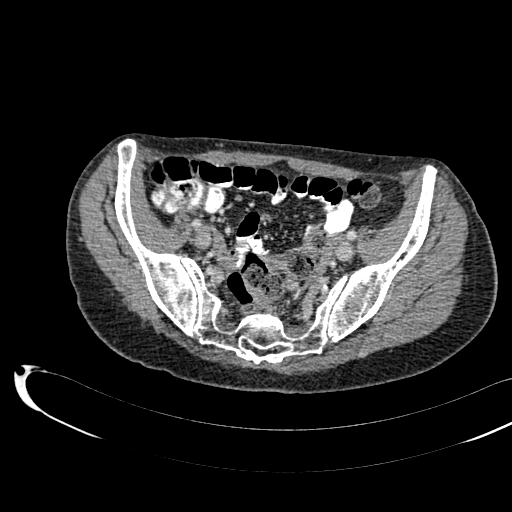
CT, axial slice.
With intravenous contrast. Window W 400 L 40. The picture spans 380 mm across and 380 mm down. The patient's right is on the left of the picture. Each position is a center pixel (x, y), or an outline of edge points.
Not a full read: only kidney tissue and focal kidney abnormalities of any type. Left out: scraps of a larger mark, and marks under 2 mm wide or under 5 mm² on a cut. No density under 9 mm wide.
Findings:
The slice lies below the level of the kidneys, by roughly 12 cm; no kidney tissue is cut.